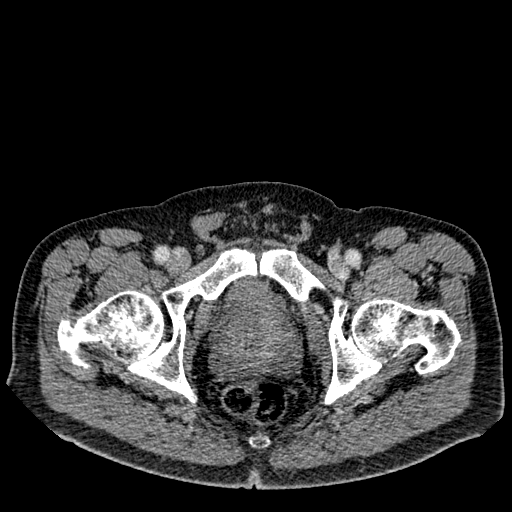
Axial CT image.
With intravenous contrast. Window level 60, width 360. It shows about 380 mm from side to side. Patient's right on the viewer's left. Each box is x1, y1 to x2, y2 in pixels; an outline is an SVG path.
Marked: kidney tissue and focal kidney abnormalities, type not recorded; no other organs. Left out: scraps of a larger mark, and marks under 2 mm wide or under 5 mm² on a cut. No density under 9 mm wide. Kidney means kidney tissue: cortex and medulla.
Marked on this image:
This slice is about 17 cm below the level of the kidney and shows no kidney.